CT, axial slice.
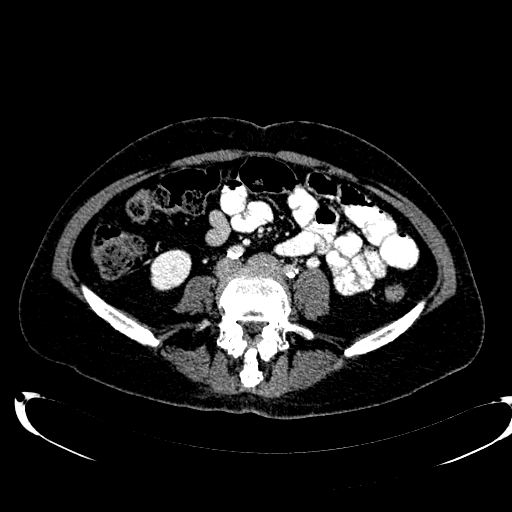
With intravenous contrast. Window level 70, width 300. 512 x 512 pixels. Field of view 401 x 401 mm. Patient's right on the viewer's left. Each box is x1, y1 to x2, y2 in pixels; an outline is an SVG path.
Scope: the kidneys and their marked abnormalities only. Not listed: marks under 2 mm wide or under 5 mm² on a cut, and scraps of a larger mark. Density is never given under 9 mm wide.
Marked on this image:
Right kidney x1=149 y1=248 x2=193 y2=291; the slice crosses its lower pole. The left kidney is not seen on this cut.
No focal abnormality is recorded in the right kidney on this cut.